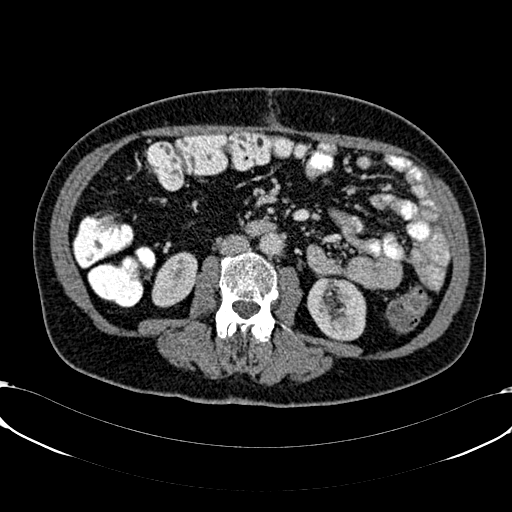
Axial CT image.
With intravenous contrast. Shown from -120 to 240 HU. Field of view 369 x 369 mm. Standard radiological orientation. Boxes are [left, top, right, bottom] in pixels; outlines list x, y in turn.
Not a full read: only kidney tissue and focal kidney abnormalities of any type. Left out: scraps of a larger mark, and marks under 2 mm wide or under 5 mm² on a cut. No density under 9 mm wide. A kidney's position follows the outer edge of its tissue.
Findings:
The right renal parenchyma is at [150, 251, 200, 309], at the level of its lower pole. The left renal parenchyma is at [305, 276, 368, 343]; the slice crosses its lower pole.
| Finding and side | Description | Size on this cut | Attenuation | Position |
|---|---|---|---|---|
| focal abnormality, right kidney | smaller than 5 mm in this plane | - | - | [178, 258, 184, 265] |
| focal abnormality, left kidney | anterior part | 0.6 x 0.6 cm | - | [326, 278, 336, 288] |